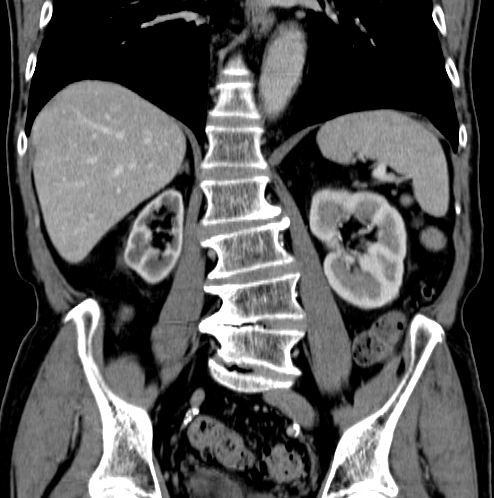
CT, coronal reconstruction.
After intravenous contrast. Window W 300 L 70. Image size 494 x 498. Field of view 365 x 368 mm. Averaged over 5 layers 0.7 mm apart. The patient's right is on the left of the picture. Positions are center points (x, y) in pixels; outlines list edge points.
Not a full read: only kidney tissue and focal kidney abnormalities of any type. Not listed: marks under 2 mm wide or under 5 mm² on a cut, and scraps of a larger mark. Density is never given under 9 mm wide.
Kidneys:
Right kidney tissue: outline (170, 187) (175, 187) (180, 192) (184, 203) (182, 246) (179, 257) (168, 276) (157, 284) (150, 284) (127, 266) (124, 260) (124, 252) (133, 226) (140, 213) (151, 201). Left kidney tissue: outline (322, 188) (345, 189) (350, 192) (374, 192) (383, 196) (399, 212) (399, 214) (402, 217) (407, 235) (407, 251) (403, 262) (403, 279) (398, 296) (388, 305) (385, 305) (380, 309) (361, 309) (339, 297) (331, 287) (324, 271) (324, 261) (328, 250) (326, 246) (314, 235) (310, 228) (312, 197) (317, 191).
Right renal focal lesion, at center (133, 259); seen only at its margin on this cut.
No focal abnormality is marked in the left kidney on this image.